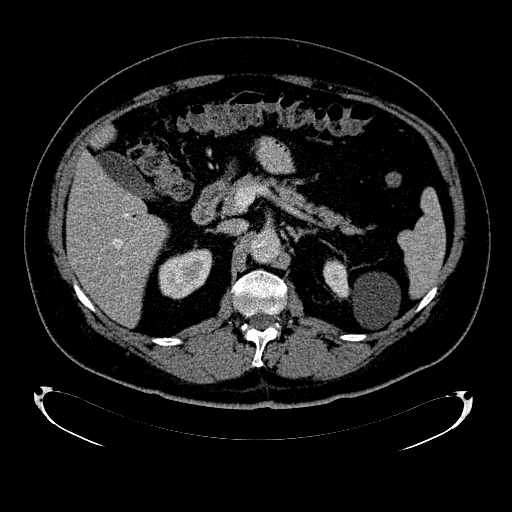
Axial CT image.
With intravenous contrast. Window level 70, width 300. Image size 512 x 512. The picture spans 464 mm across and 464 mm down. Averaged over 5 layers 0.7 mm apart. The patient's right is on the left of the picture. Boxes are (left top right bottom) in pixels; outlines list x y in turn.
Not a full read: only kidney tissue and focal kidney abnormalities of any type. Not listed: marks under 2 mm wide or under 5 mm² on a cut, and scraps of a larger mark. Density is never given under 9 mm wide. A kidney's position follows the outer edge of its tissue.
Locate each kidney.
Right kidney tissue: outline (196 250 207 250 210 252 212 256 210 271 205 283 198 290 184 298 170 298 163 293 160 288 160 268 168 259); the slice crosses its upper third. Left kidney tissue: outline (331 260 337 260 341 262 347 269 347 278 349 285 349 293 347 297 342 297 336 294 331 289 324 278 324 267).
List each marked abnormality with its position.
The left kidney has a focal lesion of 52 mm, posterolateral part, outline (373 272 380 274 385 273 390 276 397 283 401 292 401 300 397 315 393 318 392 321 388 322 378 329 370 329 362 326 355 317 353 306 353 290 355 288 354 284 357 281 357 279 361 276); average density 0 HU, near water density.
The right kidney shows no marked focal lesion here.